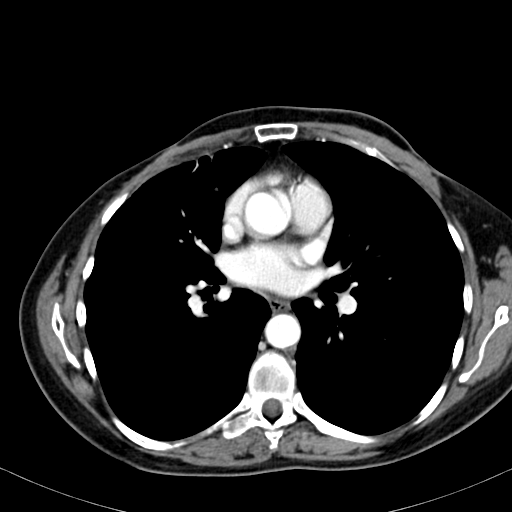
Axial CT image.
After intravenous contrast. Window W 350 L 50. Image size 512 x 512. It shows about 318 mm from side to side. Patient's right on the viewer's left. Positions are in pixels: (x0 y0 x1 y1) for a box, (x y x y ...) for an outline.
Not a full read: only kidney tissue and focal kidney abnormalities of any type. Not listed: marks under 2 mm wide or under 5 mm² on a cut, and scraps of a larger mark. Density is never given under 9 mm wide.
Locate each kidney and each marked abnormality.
This slice is roughly 12 cm above the level of the kidneys and shows no kidney.